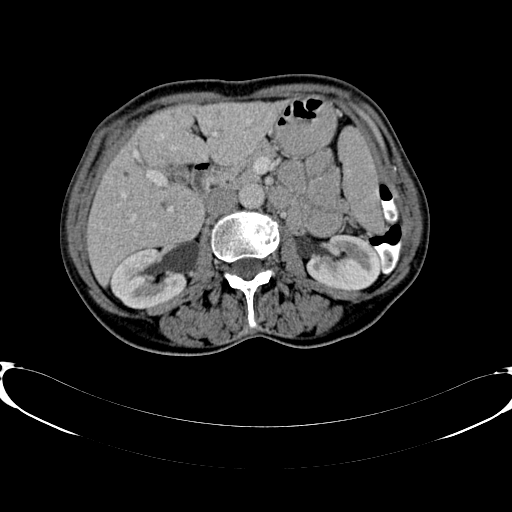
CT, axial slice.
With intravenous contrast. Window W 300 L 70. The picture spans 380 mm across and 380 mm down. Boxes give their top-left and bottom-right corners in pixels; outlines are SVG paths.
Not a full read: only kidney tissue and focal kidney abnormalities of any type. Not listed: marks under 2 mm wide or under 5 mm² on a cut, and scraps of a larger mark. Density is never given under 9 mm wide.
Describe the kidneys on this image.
The right renal parenchyma is at x1=110 y1=247 x2=188 y2=311, cut through its mid portion. Left kidney tissue: x1=305 y1=233 x2=383 y2=293; the slice crosses its mid portion.
No lesion is recorded in either kidney on this cut.